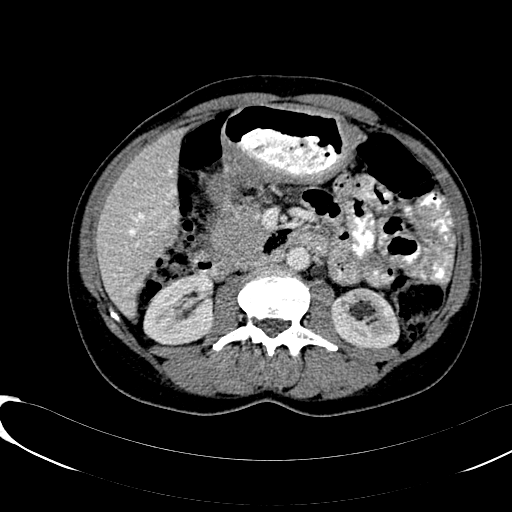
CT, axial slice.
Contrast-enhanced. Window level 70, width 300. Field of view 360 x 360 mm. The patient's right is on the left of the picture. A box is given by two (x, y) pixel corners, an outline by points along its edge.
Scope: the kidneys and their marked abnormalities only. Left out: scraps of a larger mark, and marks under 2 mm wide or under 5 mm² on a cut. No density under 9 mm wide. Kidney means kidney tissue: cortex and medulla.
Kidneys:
Right kidney tissue: (142, 272)-(215, 346). The left renal parenchyma is at (332, 287)-(402, 350).
No focal abnormality is marked in either kidney on this image.